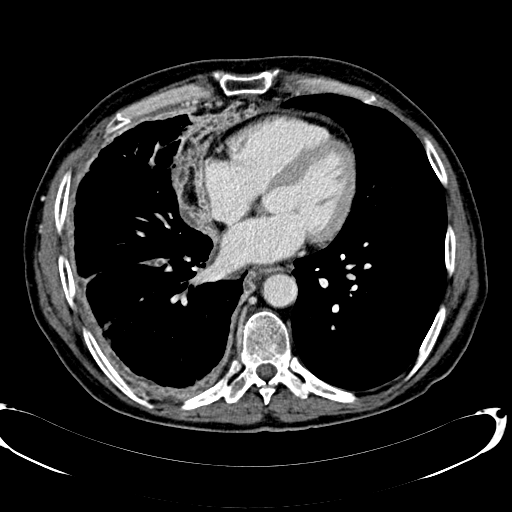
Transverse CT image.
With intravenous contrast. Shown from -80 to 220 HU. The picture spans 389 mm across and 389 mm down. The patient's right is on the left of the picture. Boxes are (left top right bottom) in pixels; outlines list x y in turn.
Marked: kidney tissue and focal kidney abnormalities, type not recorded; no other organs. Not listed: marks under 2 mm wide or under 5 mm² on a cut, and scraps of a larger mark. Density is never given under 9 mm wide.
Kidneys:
No kidney is on this slice, which lies about 10 cm above the level of the kidney.